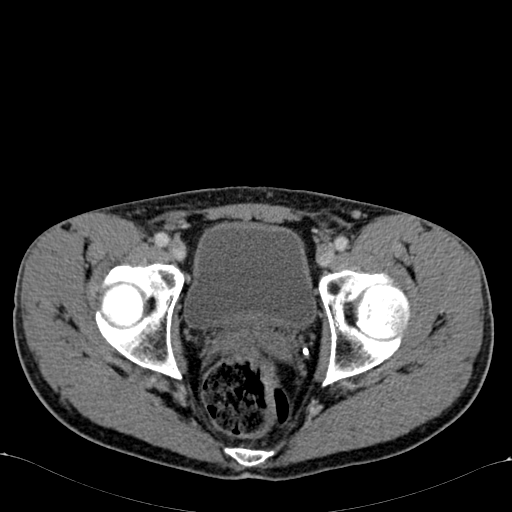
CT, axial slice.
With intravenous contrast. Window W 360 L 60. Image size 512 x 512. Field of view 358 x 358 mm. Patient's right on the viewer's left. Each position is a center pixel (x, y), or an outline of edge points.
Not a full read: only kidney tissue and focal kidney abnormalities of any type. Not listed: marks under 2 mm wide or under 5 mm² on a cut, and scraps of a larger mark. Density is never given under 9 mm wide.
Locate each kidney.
This slice is about 15 cm below the level of the kidney and shows no kidney.
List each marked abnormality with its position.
None.